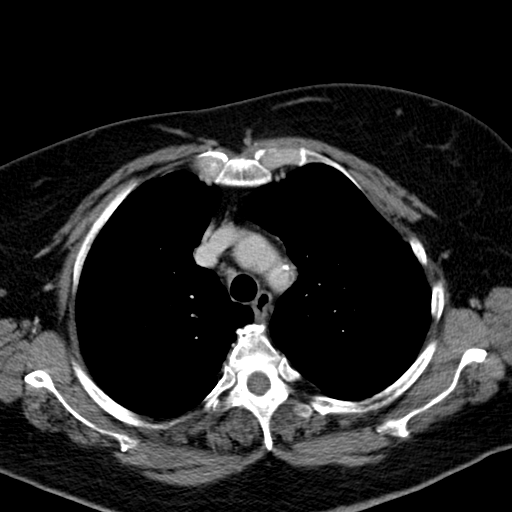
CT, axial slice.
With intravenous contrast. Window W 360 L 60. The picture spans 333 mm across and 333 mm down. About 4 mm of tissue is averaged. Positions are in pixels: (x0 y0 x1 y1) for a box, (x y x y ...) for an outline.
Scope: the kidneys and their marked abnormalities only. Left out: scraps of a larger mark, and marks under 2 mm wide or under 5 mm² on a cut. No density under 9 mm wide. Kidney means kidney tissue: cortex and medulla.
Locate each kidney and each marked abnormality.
The slice lies above the level of the kidneys, by about 19 cm; no kidney tissue is cut.